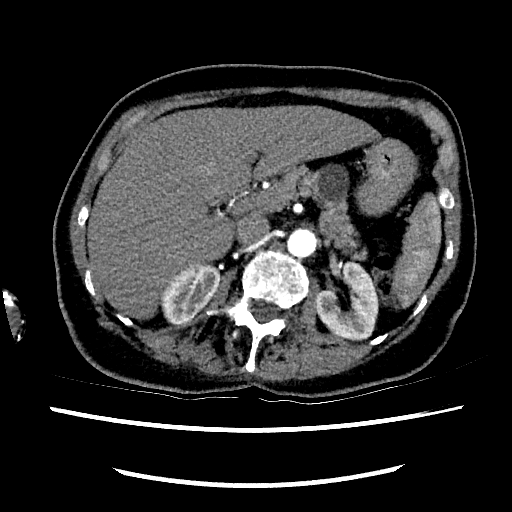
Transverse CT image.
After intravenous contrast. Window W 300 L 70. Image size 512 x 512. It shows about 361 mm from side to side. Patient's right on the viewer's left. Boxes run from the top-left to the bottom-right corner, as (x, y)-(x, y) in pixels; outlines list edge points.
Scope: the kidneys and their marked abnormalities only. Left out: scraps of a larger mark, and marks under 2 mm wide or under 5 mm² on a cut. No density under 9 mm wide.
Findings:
The right renal parenchyma is at (161, 265)-(222, 327); the slice crosses its upper pole. Left kidney (314, 260)-(380, 342).
No focal abnormality is marked in either kidney on this image.